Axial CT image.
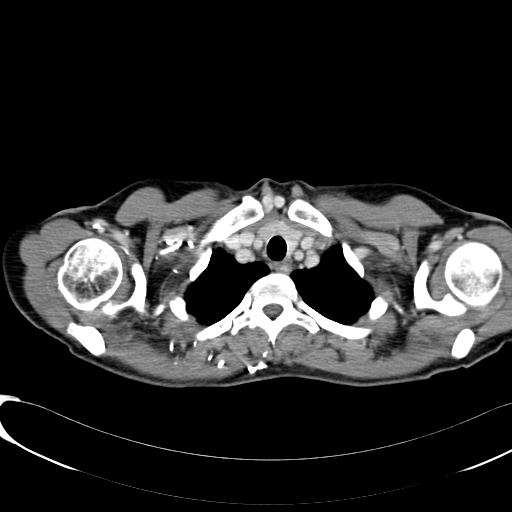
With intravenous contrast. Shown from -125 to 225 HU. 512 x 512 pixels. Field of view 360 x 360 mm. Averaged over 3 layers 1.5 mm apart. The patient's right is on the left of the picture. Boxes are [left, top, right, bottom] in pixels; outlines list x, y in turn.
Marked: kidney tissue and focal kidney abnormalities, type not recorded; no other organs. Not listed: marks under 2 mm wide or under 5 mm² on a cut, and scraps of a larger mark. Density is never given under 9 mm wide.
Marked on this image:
The slice lies above the level of the kidneys, by roughly 23 cm; no kidney tissue is cut.